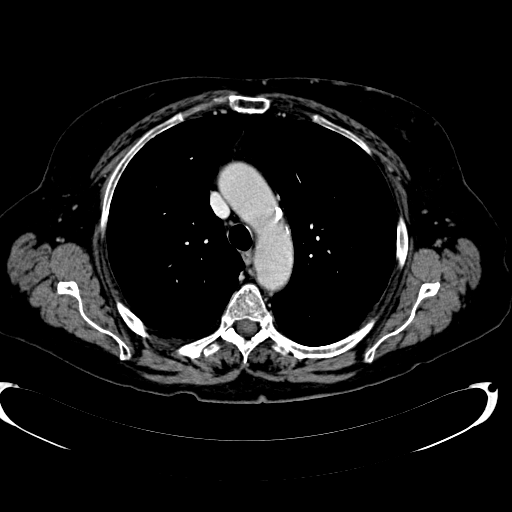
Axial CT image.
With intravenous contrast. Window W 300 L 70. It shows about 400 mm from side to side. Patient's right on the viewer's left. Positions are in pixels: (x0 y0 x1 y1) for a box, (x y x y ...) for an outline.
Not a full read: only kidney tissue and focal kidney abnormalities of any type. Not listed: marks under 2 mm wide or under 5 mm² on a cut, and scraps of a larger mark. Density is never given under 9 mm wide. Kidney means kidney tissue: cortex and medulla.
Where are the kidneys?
The slice lies above the level of the kidneys, by roughly 22 cm; no kidney tissue is cut.
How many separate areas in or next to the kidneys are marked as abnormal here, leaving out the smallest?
None.